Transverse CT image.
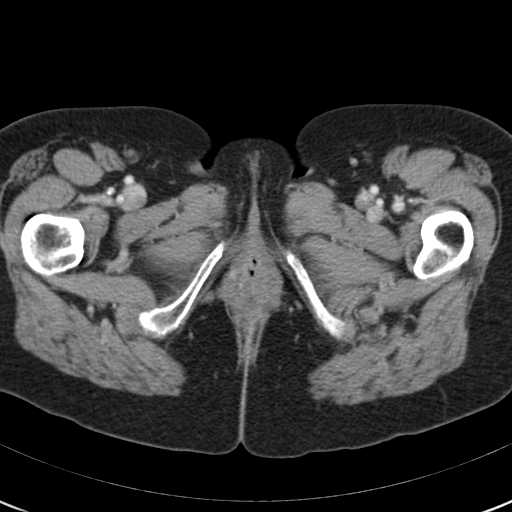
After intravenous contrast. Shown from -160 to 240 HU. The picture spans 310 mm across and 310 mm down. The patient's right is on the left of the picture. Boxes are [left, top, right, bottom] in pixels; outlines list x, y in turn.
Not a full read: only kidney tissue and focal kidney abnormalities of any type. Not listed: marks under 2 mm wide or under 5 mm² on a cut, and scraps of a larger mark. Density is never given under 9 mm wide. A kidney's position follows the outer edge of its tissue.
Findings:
The slice lies below the level of the kidneys, by roughly 25 cm; no kidney tissue is cut.